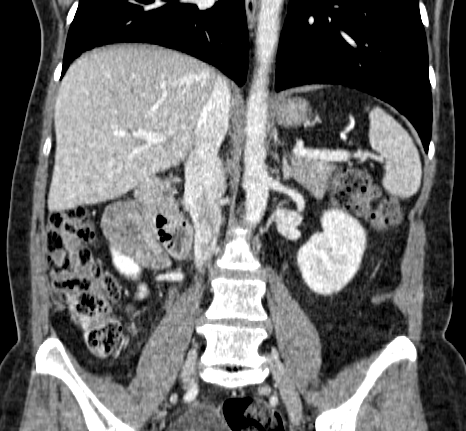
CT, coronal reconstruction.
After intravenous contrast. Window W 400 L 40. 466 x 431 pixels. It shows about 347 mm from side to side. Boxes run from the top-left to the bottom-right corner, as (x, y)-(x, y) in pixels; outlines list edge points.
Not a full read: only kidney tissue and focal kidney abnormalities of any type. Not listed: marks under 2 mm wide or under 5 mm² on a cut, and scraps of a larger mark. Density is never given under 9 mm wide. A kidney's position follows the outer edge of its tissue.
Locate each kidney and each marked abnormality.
No right kidney on this image. Left kidney tissue: outline (326, 210) (341, 210) (360, 222) (360, 224) (365, 230) (366, 246) (361, 259) (360, 266) (356, 274) (350, 280) (350, 282) (342, 290) (339, 290) (333, 294) (317, 294) (311, 290) (303, 280) (298, 264) (296, 262) (296, 255) (299, 248) (303, 244) (305, 244) (314, 235) (315, 232) (320, 232) (322, 230) (321, 218) (322, 214).
No focal abnormality is marked in the left kidney on this image.